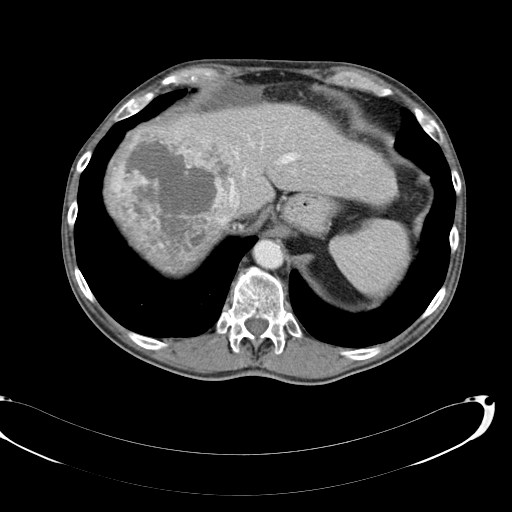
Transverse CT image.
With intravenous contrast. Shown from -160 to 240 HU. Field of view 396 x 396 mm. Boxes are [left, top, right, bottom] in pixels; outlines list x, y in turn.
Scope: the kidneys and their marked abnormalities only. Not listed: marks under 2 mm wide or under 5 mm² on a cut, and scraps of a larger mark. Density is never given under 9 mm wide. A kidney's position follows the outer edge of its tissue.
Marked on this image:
No kidney is on this slice, which lies less than 3 cm above the level of the kidney.